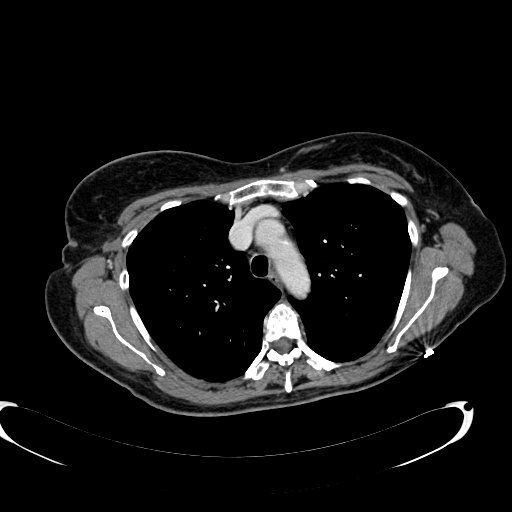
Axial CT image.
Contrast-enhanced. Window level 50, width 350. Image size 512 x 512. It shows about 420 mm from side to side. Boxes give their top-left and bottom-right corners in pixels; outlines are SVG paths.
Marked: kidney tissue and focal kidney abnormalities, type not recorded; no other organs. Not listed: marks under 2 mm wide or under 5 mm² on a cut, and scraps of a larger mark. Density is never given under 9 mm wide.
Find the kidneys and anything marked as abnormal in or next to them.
The slice lies above the level of the kidneys, by about 18 cm; no kidney tissue is cut.